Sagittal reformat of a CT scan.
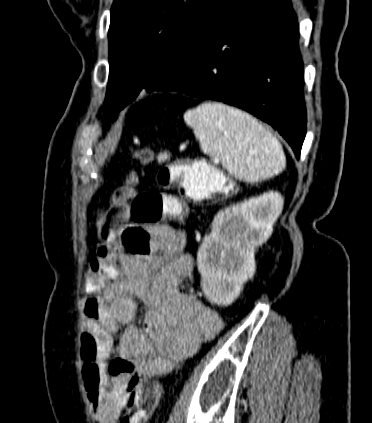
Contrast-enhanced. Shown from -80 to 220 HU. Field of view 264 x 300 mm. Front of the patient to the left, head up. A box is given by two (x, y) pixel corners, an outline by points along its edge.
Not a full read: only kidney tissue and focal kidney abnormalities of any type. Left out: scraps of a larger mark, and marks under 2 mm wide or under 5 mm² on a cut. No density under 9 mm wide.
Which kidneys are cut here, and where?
Left kidney tissue: outline (268, 193) (278, 193) (284, 202) (278, 215) (272, 234) (269, 239) (256, 251) (255, 274) (252, 279) (250, 279) (243, 287) (241, 296) (238, 298) (238, 300) (231, 305) (226, 305) (224, 307) (220, 305) (215, 305) (208, 300) (202, 293) (201, 276) (197, 262) (198, 250) (200, 248) (201, 243) (208, 233) (211, 231) (211, 224) (219, 214) (236, 203) (239, 203) (241, 201) (248, 201) (256, 197) (261, 197).
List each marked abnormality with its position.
No focal abnormality is recorded in the left kidney on this cut.